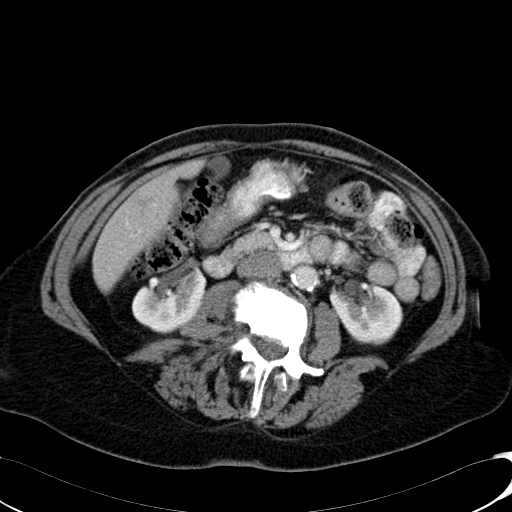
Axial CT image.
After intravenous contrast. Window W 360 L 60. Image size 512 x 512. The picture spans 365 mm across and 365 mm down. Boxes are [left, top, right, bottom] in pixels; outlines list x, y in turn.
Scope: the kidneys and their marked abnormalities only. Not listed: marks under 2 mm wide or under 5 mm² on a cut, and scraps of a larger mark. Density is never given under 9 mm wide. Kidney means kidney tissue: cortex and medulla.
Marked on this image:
Right kidney tissue: outline [195, 268, 198, 268, 201, 271, 203, 277, 205, 278, 205, 292, 203, 293, 201, 309, 198, 311, 194, 318, 192, 318, 187, 324, 183, 325, 182, 327, 176, 328, 174, 331, 171, 332, 157, 332, 152, 328, 146, 327, 145, 325, 137, 321, 133, 314, 133, 300, 140, 290, 143, 288, 154, 288, 154, 291, 157, 293, 168, 293, 173, 291, 175, 293, 177, 291, 179, 279, 183, 278, 184, 276, 190, 275, 195, 270]. Left kidney tissue: outline [375, 286, 380, 286, 381, 288, 389, 290, 391, 294, 396, 297, 397, 301, 400, 303, 401, 312, 403, 313, 403, 320, 401, 321, 400, 327, 394, 333, 393, 337, 389, 341, 383, 342, 382, 344, 361, 342, 353, 338, 346, 330, 345, 326, 342, 324, 341, 319, 339, 318, 337, 311, 332, 306, 330, 300, 330, 294, 332, 292, 339, 292, 342, 295, 344, 295, 350, 302, 358, 304, 359, 306, 364, 306, 369, 302, 370, 299, 368, 292, 371, 292].
No focal abnormality is marked in either kidney on this image.